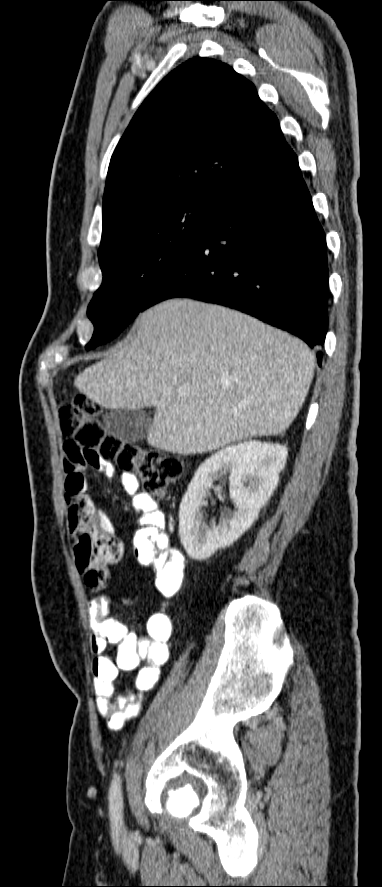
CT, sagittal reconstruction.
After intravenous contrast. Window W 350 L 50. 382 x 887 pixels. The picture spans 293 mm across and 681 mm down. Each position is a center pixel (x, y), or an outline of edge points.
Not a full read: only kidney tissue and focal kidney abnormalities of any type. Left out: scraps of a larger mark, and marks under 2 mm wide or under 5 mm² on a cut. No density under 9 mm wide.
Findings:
Right kidney tissue: outline (250, 442) (255, 442) (257, 444) (281, 444) (286, 446) (287, 457) (283, 465) (282, 471) (278, 476) (277, 488) (274, 490) (272, 498) (268, 501) (265, 506) (261, 508) (259, 515) (251, 528) (247, 530) (246, 533) (238, 539) (238, 541) (236, 541) (233, 545) (226, 549) (220, 549) (207, 561) (194, 561) (188, 555) (184, 549) (183, 544) (180, 541) (179, 510) (183, 496) (190, 485) (193, 475) (206, 459) (208, 459) (211, 455) (213, 455) (216, 452) (225, 448) (228, 448) (236, 444) (248, 444).
The right kidney shows no marked abnormality here.